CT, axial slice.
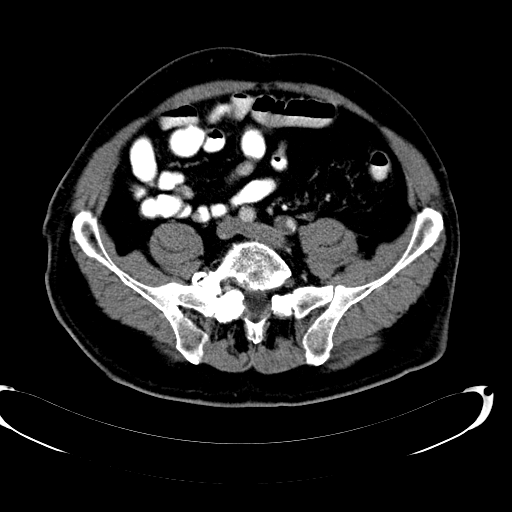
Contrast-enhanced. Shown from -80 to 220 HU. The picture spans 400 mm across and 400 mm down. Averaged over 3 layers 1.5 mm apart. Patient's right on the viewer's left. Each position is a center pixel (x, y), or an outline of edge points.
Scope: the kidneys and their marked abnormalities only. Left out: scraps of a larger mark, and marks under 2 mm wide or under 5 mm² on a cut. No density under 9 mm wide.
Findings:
No kidney is on this slice, which lies about 6 cm below the level of the kidney.